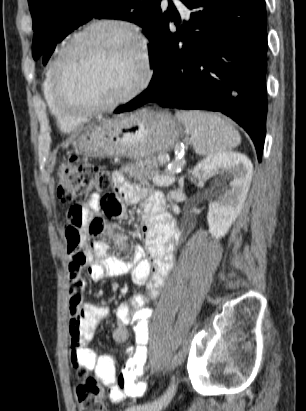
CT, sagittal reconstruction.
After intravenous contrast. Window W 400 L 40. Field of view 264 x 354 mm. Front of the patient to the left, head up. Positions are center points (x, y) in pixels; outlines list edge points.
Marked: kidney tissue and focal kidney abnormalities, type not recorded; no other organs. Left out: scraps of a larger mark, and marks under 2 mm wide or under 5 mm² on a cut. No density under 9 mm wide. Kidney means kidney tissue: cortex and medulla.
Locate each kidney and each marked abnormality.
Left kidney tissue: outline (224, 152) (244, 153) (252, 162) (254, 171) (252, 184) (250, 186) (245, 205) (242, 207) (238, 218) (222, 237) (214, 237) (210, 233) (210, 227) (208, 223) (210, 202) (212, 202) (218, 195) (220, 195) (227, 188) (230, 187) (232, 177) (225, 171) (220, 169) (208, 179) (192, 179) (192, 171) (198, 162) (202, 160) (204, 157) (209, 157) (211, 155) (216, 155) (218, 153).
No focal abnormality is marked in the left kidney on this image.